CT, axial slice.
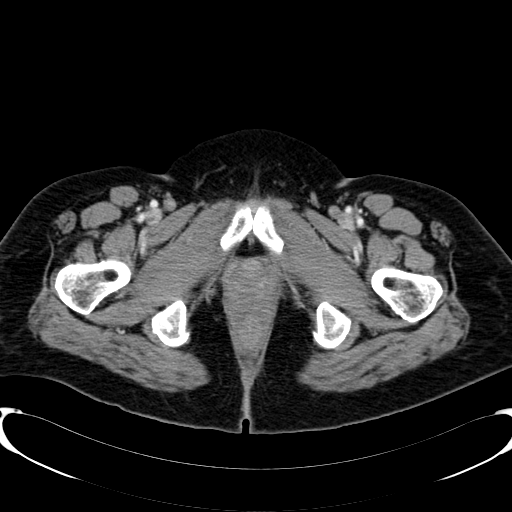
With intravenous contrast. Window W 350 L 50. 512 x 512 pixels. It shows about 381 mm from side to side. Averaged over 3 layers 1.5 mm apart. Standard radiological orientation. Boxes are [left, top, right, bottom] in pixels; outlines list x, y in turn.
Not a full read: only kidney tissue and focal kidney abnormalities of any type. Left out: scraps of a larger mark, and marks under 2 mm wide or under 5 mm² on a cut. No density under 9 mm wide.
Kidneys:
No kidney is on this slice, which lies roughly 20 cm below the level of the kidneys.